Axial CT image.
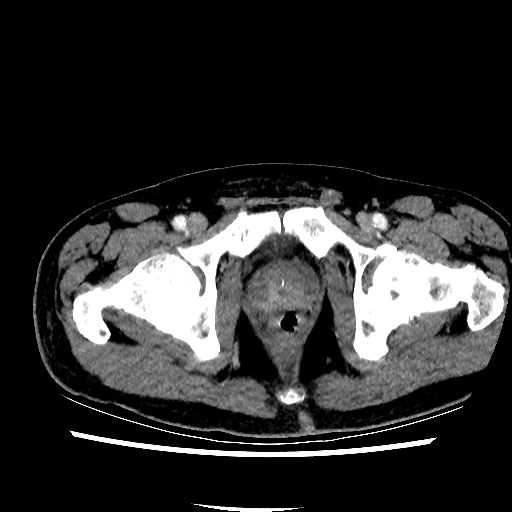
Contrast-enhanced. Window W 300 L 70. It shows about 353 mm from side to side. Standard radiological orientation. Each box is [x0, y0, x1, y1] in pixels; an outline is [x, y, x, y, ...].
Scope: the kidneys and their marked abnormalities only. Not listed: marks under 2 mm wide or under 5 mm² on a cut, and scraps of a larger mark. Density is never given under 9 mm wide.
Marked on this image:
This slice is roughly 20 cm below the level of the kidneys and shows no kidney.